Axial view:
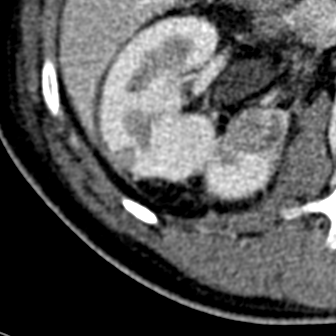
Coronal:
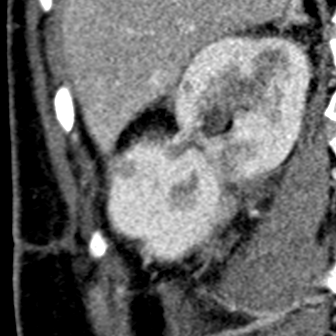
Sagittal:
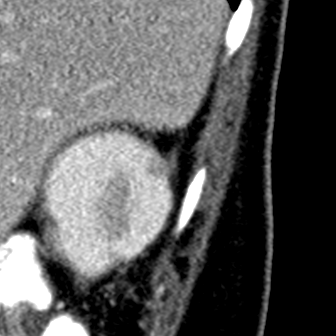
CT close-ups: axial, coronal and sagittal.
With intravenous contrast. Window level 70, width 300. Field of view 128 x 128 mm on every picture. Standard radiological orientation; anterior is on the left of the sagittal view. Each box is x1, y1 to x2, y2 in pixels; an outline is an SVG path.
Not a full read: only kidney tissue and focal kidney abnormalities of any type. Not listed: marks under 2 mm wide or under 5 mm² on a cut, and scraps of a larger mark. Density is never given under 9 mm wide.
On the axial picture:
Right kidney tissue: outline M179 18H199L206 20L213 29L215 27L217 33V44L209 51V56L207 59L190 76L180 81L168 95V100L182 120L185 122H209L213 124L214 128L219 133L228 131V140L231 144L242 148L265 151L273 147L276 141L280 138L284 124L280 112L286 111L290 115L288 135L283 141V147L278 159L268 174V177L254 193L249 195H222L203 182L201 176H188L180 179H164L167 178L159 176H139L134 173L135 170L132 166L133 155L128 150L117 152L112 151L105 138H103L101 124V102L103 88L105 90L106 88V83L109 81L112 67L116 58L131 41L146 29L163 19Z, at the level of its interpolar region.
| Finding and side | Description | Size on this cut | Attenuation | Position |
|---|---|---|---|---|
| abnormality, right kidney | posterolateral part | 9 x 9 mm | - | x1=108 y1=148 x2=135 y2=173 |
| abnormality, right kidney | medial part | 22 x 18 mm | average density 80 HU, lower than the kidney tissue beside it (about 110 HU) | x1=226 y1=105 x2=286 y2=153 |
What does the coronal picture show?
Right kidney tissue: outline M228 37H275L297 45L301 49L305 58L310 63L311 77L308 84L305 109L300 124V132L298 137L292 142L291 150L285 154L279 167L270 178H249L228 186L227 188L230 194L234 196L246 197L250 201L246 204L240 205L226 217L223 226L215 233L209 243L189 255L183 257H167L158 253L142 236L133 233H121L112 226L109 204L113 180L116 177L127 178L134 173L132 167L125 160V155L130 149L137 145L156 147L167 141L172 136L177 127L178 120V93L191 62L196 57L201 55L207 47Z.
| Finding and side | Description | Size on this cut | Attenuation | Position |
|---|---|---|---|---|
| abnormality, right kidney | lateral interpolar region | 11 x 8 mm | - | x1=106 y1=154 x2=137 y2=181 |
| abnormality, right kidney | - | 10 x 3 mm | - | x1=229 y1=139 x2=261 y2=151 |
| abnormality, right kidney | only its edge is cut here | - | - | x1=235 y1=176 x2=274 y2=190 |
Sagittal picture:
The right renal parenchyma is at x1=45 y1=131 x2=174 y2=275.
| Finding and side | Description | Size on this cut | Attenuation | Position |
|---|---|---|---|---|
| abnormality, right kidney | posterior part | 9 x 8 mm | - | x1=148 y1=153 x2=174 y2=180 |
The abnormality at x1=108 y1=148 x2=135 y2=173 (axial), x1=106 y1=154 x2=137 y2=181 (coronal) and x1=148 y1=153 x2=174 y2=180 (sagittal) is one and the same: right kidney, posterolateral interpolar region, 10 mm wide, 8 mm deep and 9 mm tall on these cuts.